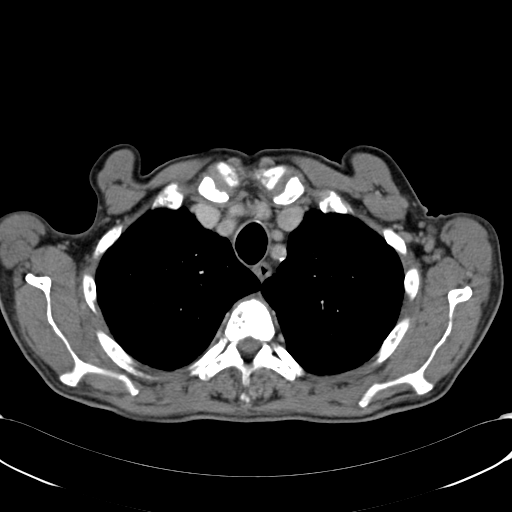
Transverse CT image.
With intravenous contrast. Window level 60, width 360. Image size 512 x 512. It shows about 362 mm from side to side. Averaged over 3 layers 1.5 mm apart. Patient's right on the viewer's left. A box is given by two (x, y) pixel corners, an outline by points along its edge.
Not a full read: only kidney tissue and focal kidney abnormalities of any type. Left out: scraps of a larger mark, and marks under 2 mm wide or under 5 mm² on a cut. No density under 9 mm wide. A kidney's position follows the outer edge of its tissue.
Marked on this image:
This slice is about 24 cm above the level of the kidneys and shows no kidney.